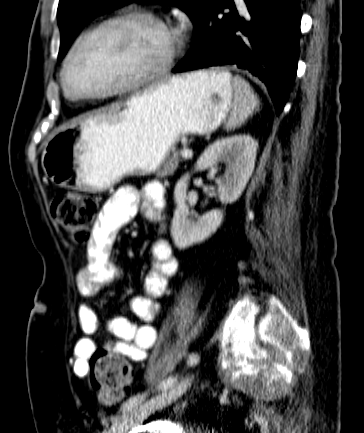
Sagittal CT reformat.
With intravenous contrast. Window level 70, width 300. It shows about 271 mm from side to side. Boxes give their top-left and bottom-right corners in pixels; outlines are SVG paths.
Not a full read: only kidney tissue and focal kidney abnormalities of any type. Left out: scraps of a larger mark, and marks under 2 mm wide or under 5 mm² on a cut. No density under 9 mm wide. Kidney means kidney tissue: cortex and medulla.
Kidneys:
Left kidney tissue: in two parts, outline M189 174L185 201L191 214V218L199 219L203 214L212 209H220L223 214L220 227L208 238L189 247L182 248L178 247L175 244L171 236L176 206L174 191L178 183V180Z and outline M243 133L250 135L258 143L256 150V158L254 161V167L249 178V182L238 199L235 202L226 204L221 201L218 184V180L225 169V165L222 163L218 167L219 170L217 172L208 169L197 171L196 164L207 147L218 139H224L226 137H232Z.
The left kidney shows no marked focal lesion here.